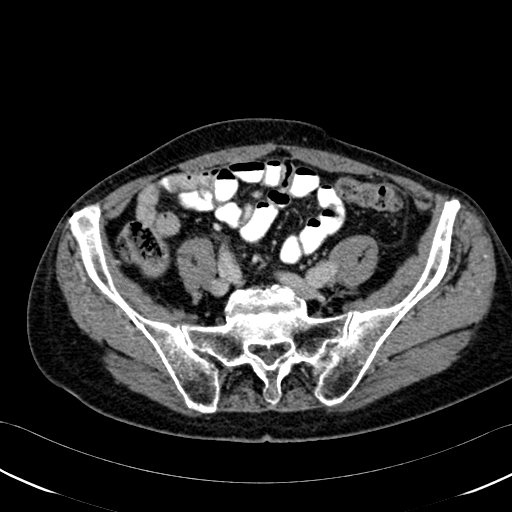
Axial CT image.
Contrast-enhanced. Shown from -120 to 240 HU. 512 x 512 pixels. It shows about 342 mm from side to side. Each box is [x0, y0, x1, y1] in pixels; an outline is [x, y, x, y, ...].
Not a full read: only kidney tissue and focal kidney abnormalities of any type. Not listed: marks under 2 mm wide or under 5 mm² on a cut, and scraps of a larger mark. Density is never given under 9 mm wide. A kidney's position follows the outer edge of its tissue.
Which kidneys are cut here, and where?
The slice lies below the level of the kidneys, by roughly 5 cm; no kidney tissue is cut.
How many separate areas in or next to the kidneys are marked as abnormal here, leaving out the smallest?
None.